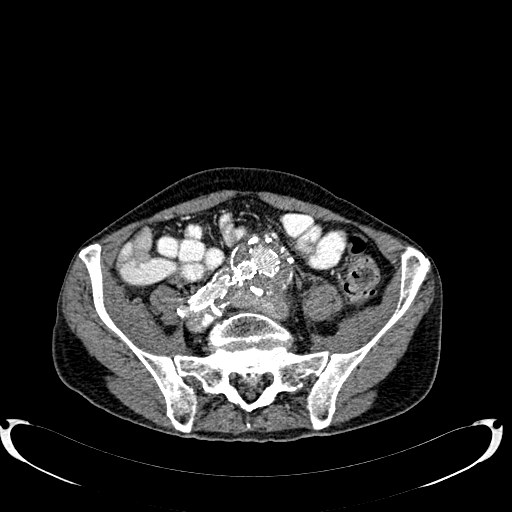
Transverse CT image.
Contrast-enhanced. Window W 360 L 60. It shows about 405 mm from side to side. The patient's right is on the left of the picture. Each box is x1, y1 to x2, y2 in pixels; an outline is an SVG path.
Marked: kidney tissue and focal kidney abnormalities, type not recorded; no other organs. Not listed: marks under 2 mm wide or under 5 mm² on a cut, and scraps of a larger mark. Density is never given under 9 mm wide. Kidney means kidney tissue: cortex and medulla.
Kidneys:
This slice is roughly 5 cm below the level of the kidney and shows no kidney.